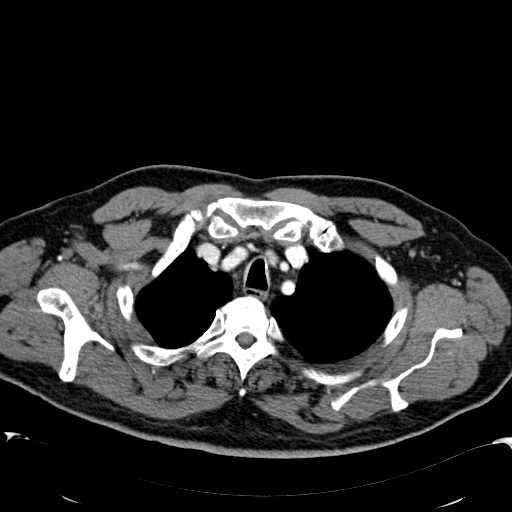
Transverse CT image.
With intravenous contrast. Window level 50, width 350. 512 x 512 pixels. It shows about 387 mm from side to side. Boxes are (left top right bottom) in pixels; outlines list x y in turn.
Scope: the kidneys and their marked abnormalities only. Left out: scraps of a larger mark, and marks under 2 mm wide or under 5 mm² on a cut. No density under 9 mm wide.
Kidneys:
No kidney is on this slice, which lies roughly 22 cm above the level of the kidneys.